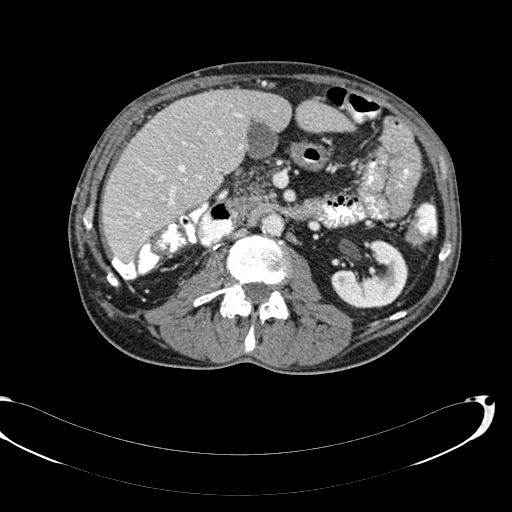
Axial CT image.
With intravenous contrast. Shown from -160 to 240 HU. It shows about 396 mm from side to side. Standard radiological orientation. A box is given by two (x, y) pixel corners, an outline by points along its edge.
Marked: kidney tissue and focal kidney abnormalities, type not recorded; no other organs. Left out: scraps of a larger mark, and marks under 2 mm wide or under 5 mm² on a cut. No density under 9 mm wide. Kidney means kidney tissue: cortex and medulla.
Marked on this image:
The right renal fossa holds no kidney. Left kidney (330, 238)-(409, 310).
No focal abnormality is marked in the left kidney on this image.